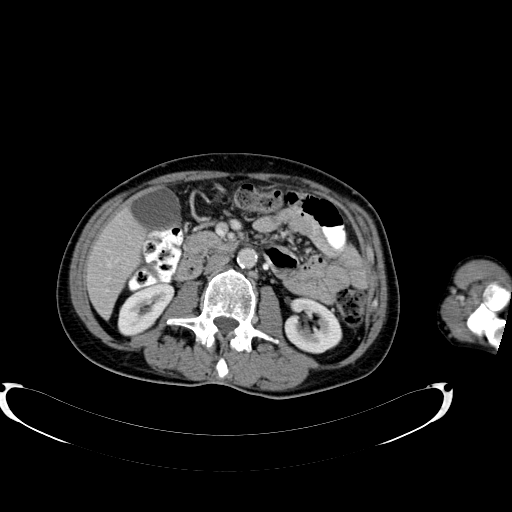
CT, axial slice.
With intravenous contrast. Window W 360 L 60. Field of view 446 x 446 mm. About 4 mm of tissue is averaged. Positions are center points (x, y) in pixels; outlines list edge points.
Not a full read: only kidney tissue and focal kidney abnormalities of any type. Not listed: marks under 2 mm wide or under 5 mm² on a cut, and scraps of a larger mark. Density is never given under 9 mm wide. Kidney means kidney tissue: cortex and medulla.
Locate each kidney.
Right kidney tissue: outline (160, 283) (169, 284) (173, 286) (175, 290) (174, 297) (168, 307) (159, 315) (155, 323) (144, 332) (135, 335) (122, 334) (118, 328) (118, 317) (125, 301) (136, 292). Left kidney tissue: outline (300, 298) (318, 302) (326, 307) (334, 315) (341, 326) (342, 338) (340, 342) (333, 348) (322, 353) (312, 353) (296, 347) (290, 341) (285, 329) (285, 323) (292, 316) (300, 317) (299, 328) (306, 333) (312, 334) (317, 329) (319, 330) (321, 328) (317, 314) (306, 314) (303, 311) (295, 313) (292, 310) (292, 302) (295, 300) (294, 299).
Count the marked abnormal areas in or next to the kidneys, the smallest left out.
None.
No focal abnormality is marked in either kidney on this image.